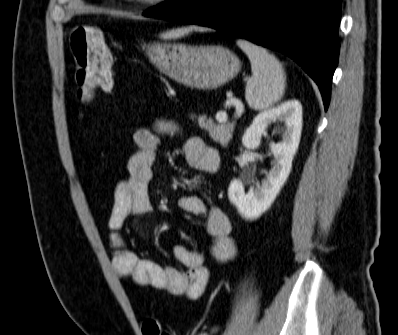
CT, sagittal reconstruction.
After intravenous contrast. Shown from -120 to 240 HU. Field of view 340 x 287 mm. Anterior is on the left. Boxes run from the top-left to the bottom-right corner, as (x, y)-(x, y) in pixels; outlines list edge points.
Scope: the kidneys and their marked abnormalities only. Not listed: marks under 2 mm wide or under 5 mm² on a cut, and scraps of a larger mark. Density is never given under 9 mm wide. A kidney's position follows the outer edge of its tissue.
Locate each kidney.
Left kidney tissue: outline (290, 99) (298, 100) (302, 106) (301, 139) (292, 166) (288, 173) (287, 179) (280, 188) (270, 207) (262, 214) (255, 217) (249, 217) (242, 214) (229, 198) (228, 187) (233, 180) (238, 180) (242, 185) (243, 193) (246, 196) (254, 188) (258, 187) (261, 182) (267, 178) (273, 160) (273, 153) (270, 144) (275, 144) (278, 142) (281, 139) (281, 135) (286, 130) (286, 129) (281, 121) (273, 122) (268, 132) (261, 136) (259, 145) (254, 149) (245, 147) (244, 132) (262, 112) (279, 106).
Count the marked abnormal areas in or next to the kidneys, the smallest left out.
None.
No focal lesion is recorded in the left kidney on this cut.